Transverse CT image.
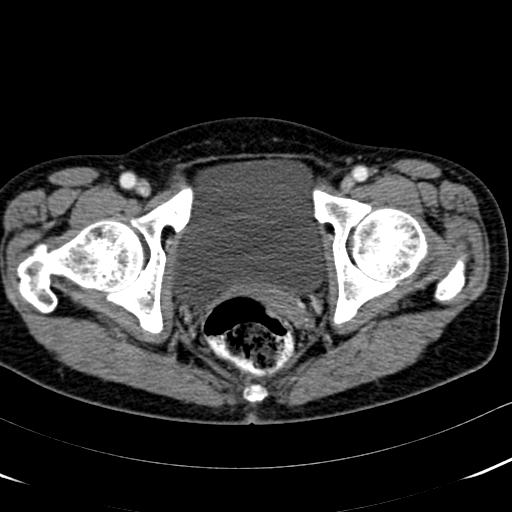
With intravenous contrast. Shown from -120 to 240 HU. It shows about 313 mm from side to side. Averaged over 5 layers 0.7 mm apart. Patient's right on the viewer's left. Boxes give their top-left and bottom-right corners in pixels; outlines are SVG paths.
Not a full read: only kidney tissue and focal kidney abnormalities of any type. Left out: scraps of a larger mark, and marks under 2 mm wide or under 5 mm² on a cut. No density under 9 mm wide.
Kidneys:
No kidney is on this slice, which lies about 18 cm below the level of the kidneys.